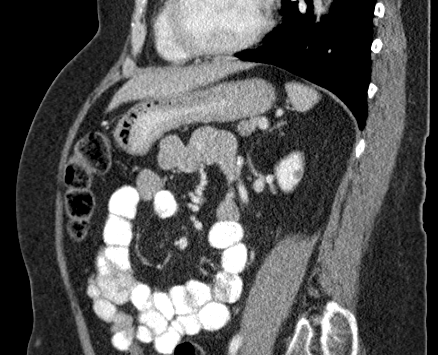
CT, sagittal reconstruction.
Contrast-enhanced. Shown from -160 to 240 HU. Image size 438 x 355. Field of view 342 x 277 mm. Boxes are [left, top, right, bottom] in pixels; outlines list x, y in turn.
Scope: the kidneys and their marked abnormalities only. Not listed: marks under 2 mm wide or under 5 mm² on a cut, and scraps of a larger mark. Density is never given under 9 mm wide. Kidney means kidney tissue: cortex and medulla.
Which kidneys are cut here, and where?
Left kidney tissue: outline [293, 153, 298, 153, 302, 156, 302, 170, 298, 171, 294, 175, 297, 178, 299, 178, 296, 186, 291, 191, 284, 191, 278, 183, 277, 178, 275, 175, 275, 168, 284, 158].
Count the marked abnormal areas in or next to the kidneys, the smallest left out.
One.
Focal abnormality of the left kidney, posterior part, 0.7 x 0.6 cm, at [292, 169, 303, 179].